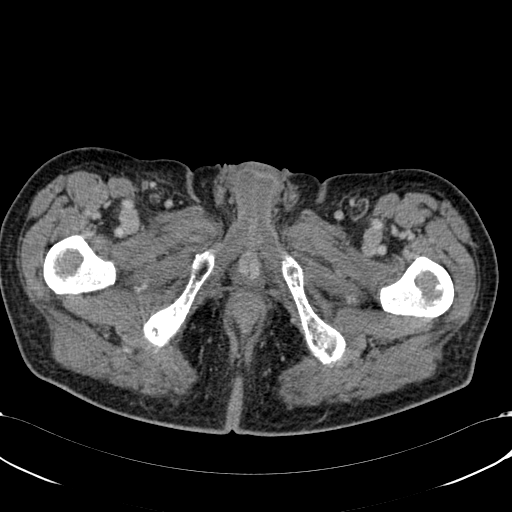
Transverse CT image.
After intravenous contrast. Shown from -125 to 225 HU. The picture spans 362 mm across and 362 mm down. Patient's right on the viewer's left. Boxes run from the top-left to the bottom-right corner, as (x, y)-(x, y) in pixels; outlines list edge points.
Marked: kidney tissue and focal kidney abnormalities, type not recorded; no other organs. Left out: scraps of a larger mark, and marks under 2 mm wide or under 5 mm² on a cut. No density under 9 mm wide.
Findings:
This slice is about 22 cm below the level of the kidneys and shows no kidney.